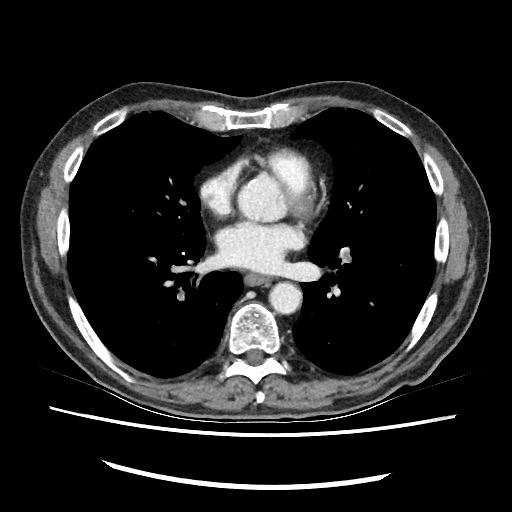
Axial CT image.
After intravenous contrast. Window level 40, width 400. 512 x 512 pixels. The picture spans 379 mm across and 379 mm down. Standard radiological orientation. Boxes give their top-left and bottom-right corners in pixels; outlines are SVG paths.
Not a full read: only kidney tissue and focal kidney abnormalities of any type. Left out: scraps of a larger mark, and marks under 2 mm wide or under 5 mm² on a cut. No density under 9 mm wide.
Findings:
This slice is roughly 12 cm above the level of the kidneys and shows no kidney.